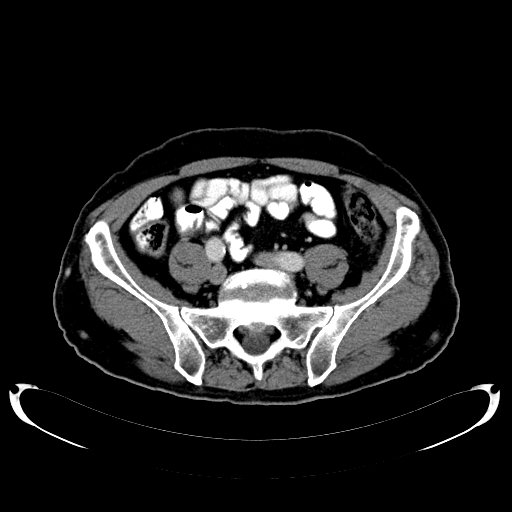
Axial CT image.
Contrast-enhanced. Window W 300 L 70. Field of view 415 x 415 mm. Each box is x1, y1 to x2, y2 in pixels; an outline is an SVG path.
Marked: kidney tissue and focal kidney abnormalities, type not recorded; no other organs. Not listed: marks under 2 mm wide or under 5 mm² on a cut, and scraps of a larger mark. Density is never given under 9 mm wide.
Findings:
This slice is about 8 cm below the level of the kidneys and shows no kidney.